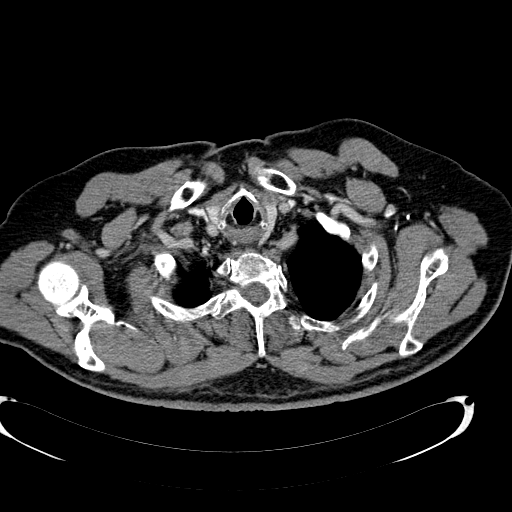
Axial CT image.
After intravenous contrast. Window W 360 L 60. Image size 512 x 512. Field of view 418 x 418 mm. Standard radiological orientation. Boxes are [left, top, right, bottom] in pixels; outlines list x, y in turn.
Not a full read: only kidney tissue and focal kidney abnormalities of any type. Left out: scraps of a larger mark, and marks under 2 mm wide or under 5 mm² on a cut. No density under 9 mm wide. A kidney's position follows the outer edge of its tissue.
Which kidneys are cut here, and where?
This slice is roughly 26 cm above the level of the kidneys and shows no kidney.
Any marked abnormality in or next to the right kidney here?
No.
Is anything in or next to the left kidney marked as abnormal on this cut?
No.